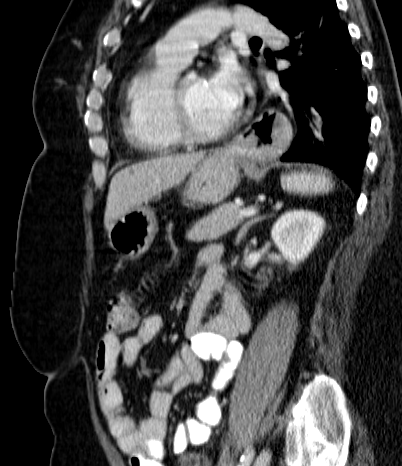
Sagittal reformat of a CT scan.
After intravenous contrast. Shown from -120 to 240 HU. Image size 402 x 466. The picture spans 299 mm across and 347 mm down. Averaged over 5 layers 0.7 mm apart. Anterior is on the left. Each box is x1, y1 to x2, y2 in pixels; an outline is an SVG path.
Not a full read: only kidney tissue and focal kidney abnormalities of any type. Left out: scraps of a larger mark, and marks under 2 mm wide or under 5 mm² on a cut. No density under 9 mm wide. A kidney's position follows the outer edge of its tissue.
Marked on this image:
Left kidney x1=270 y1=207 x2=326 y2=272.
No abnormality is recorded in the left kidney on this cut.